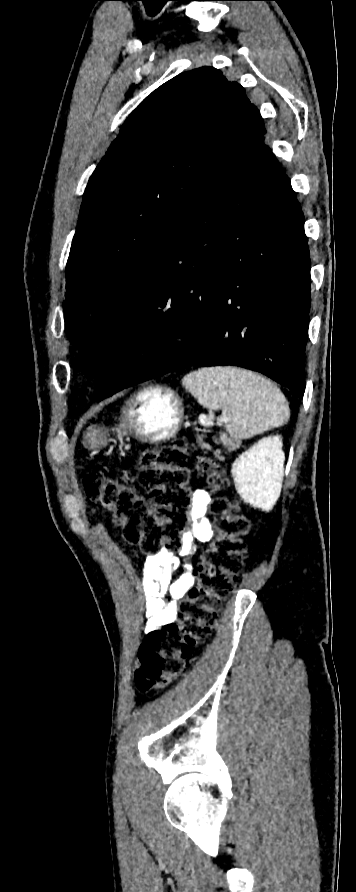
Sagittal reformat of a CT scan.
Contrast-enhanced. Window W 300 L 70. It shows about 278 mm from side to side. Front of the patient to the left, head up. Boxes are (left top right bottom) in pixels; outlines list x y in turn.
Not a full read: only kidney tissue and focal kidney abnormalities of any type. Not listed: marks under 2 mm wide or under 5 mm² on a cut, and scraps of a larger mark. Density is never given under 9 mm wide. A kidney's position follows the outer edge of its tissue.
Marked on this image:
Left kidney (229 433 286 512).
No abnormality is recorded in the left kidney on this cut.